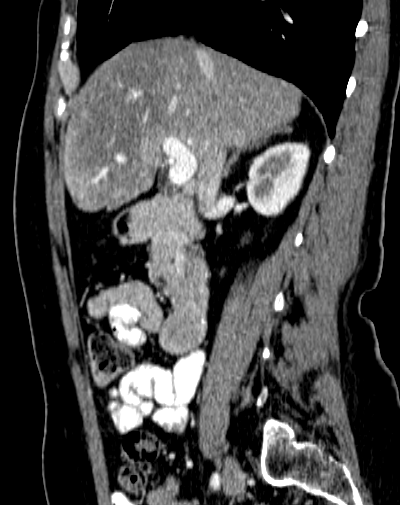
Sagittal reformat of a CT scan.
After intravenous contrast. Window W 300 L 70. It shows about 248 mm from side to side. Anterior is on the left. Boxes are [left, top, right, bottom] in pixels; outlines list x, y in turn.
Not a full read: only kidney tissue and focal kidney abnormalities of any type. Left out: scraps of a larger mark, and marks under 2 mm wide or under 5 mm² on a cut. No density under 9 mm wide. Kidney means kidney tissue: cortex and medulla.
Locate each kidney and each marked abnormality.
Right kidney tissue: outline [289, 142, 296, 143, 298, 145, 307, 146, 310, 156, 307, 161, 307, 173, 299, 187, 297, 195, 291, 203, 289, 203, 283, 210, 275, 215, 262, 215, 253, 208, 249, 202, 247, 195, 249, 167, 257, 160, 258, 155, 271, 147, 274, 147, 276, 145, 284, 145].
No focal abnormality is marked in the right kidney on this image.